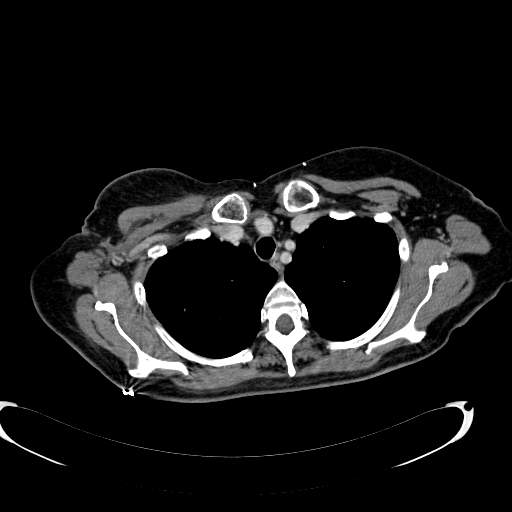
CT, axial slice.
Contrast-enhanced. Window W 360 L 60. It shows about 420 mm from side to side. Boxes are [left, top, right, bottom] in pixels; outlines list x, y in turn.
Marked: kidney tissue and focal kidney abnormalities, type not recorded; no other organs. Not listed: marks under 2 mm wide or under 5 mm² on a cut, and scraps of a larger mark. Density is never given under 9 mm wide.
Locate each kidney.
This slice is roughly 21 cm above the level of the kidneys and shows no kidney.
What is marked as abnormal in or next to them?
None.